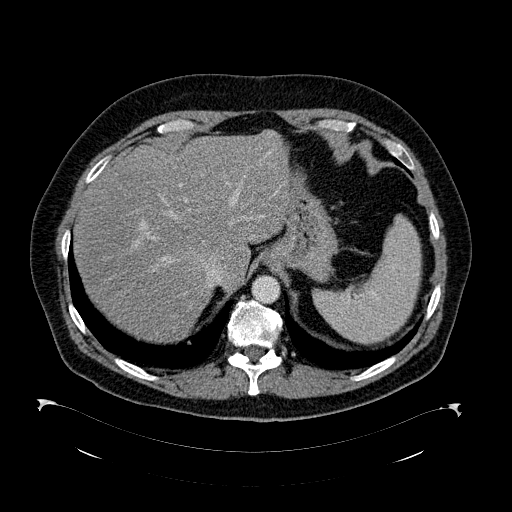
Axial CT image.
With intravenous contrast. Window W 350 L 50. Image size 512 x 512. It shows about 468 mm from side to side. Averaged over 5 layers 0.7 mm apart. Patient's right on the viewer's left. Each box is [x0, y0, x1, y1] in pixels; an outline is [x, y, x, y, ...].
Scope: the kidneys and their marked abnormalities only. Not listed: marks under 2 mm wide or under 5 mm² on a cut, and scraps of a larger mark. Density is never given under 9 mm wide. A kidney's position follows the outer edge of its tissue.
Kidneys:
No kidney is on this slice, which lies about 3 cm above the level of the kidneys.